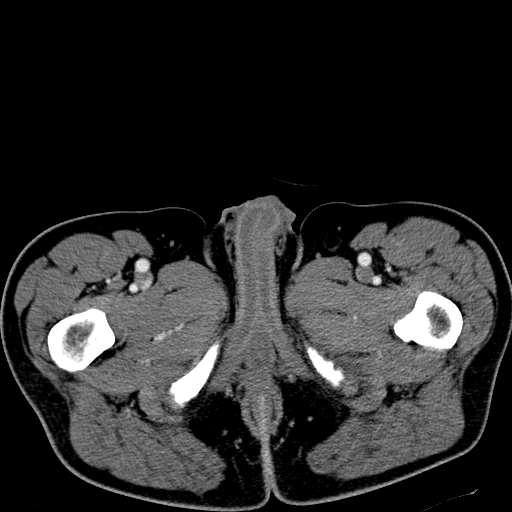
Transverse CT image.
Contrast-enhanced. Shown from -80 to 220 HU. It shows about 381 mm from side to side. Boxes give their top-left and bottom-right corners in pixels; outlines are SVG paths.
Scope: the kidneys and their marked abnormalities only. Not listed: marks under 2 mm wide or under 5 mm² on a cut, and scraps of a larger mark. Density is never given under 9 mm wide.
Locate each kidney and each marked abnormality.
The slice lies below the level of the kidneys, by about 27 cm; no kidney tissue is cut.